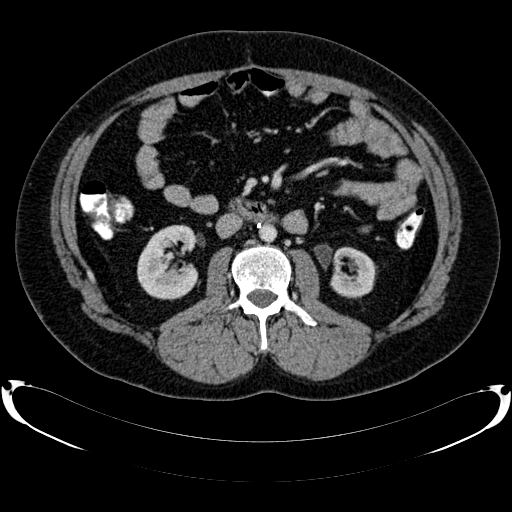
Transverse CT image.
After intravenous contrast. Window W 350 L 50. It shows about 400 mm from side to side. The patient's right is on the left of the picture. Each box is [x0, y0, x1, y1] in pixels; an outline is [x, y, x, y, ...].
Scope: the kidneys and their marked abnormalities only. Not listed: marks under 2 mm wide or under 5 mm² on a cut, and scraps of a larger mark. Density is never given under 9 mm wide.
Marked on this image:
The right renal parenchyma is at [136, 223, 199, 300]. The left renal parenchyma is at [330, 245, 378, 300], cut through its lower pole.
No focal abnormality is marked in either kidney on this image.